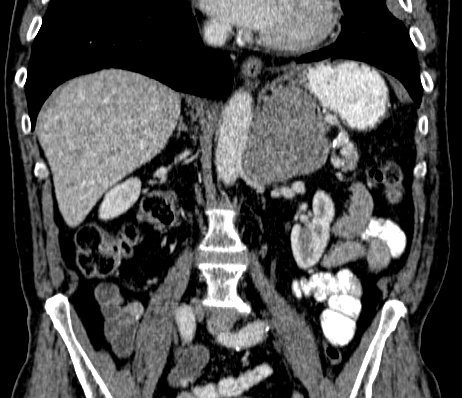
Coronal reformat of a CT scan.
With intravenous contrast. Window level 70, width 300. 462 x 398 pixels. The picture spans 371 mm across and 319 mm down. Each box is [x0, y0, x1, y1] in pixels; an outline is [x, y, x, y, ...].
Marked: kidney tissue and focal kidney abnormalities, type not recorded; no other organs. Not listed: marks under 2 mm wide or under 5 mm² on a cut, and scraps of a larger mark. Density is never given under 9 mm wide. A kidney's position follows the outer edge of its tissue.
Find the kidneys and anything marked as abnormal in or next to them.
The right renal parenchyma is at [96, 176, 143, 222]. The left renal parenchyma is at [289, 189, 337, 271].
No focal lesion is recorded in either kidney on this cut.